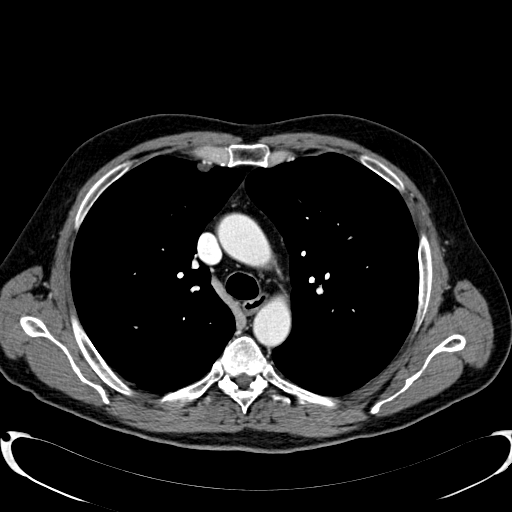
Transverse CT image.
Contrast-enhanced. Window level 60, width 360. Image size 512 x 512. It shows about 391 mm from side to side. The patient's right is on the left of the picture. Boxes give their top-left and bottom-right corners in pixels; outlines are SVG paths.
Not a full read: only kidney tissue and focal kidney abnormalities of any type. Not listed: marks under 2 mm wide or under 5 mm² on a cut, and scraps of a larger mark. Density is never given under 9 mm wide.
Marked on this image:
This slice is about 21 cm above the level of the kidney and shows no kidney.